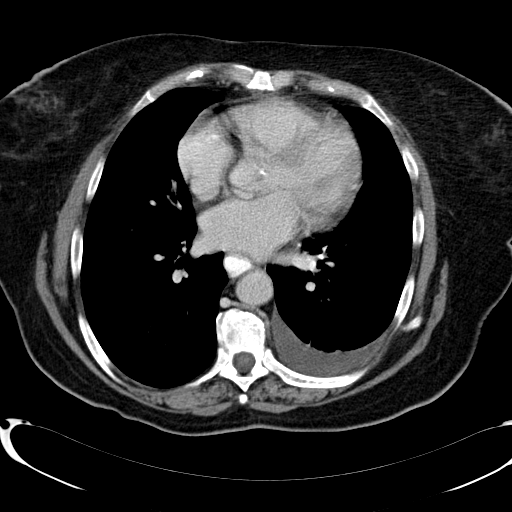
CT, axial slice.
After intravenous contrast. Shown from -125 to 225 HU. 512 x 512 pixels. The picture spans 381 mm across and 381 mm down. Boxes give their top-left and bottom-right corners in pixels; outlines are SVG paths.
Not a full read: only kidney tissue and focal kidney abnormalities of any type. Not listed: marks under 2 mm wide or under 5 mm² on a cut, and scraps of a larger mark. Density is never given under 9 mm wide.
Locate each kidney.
No kidney is on this slice, which lies roughly 10 cm above the level of the kidneys.
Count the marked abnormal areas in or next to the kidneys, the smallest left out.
None.